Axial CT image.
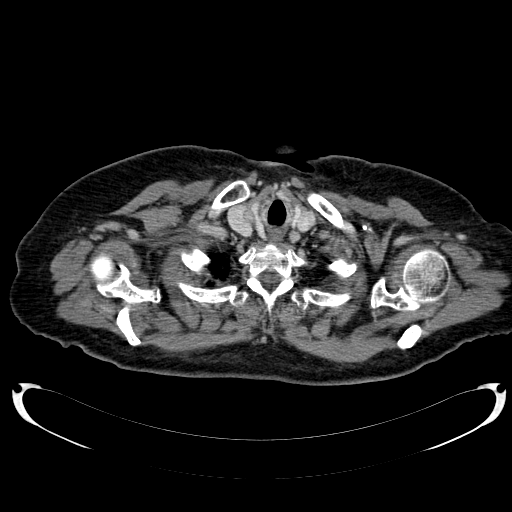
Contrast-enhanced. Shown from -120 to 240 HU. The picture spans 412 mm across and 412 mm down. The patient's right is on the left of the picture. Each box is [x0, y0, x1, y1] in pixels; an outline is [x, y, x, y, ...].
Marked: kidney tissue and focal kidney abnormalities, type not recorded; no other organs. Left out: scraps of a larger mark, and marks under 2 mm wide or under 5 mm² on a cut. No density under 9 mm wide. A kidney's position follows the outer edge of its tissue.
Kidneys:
The slice lies above the level of the kidneys, by roughly 24 cm; no kidney tissue is cut.